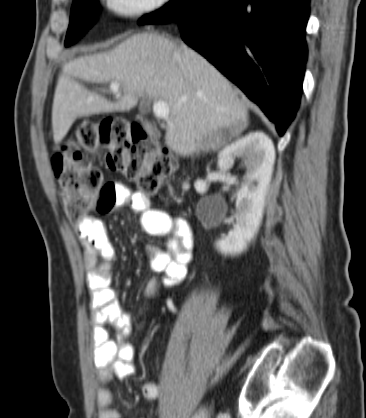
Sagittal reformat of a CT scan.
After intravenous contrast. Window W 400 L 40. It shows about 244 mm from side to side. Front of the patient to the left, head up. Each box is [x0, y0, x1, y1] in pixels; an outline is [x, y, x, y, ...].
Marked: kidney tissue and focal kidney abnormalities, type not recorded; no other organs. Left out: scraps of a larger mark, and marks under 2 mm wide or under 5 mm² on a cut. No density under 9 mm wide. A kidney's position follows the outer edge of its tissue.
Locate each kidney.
Right kidney [215, 130, 277, 257].
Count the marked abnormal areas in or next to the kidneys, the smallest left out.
One.
- Right renal abnormality, at [252, 179, 259, 187]; smaller than 5 mm in this plane.